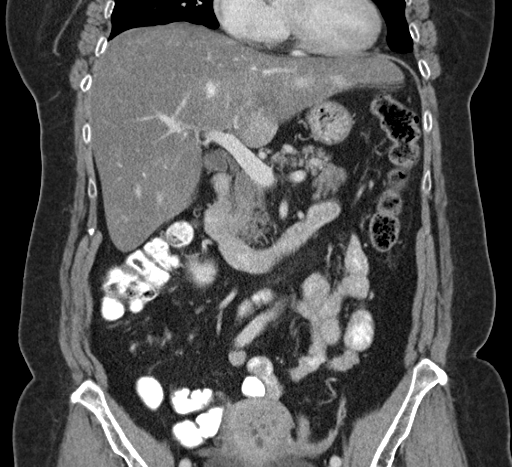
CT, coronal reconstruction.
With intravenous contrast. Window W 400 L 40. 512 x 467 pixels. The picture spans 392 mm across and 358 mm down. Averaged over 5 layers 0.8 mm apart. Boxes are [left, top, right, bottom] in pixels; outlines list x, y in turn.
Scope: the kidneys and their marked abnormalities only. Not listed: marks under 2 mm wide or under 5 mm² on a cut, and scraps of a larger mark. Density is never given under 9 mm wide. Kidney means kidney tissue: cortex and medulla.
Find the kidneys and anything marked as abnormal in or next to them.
Right kidney tissue: outline [193, 260, 199, 264, 211, 264, 213, 265, 215, 272, 214, 279, 208, 285, 201, 286, 194, 280, 189, 270, 189, 265]. The left kidney is not seen on this cut.